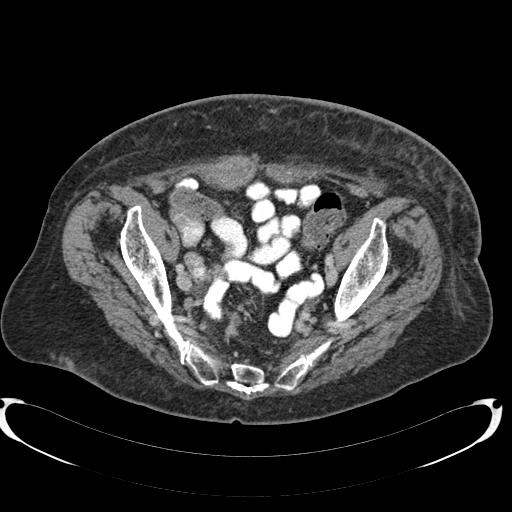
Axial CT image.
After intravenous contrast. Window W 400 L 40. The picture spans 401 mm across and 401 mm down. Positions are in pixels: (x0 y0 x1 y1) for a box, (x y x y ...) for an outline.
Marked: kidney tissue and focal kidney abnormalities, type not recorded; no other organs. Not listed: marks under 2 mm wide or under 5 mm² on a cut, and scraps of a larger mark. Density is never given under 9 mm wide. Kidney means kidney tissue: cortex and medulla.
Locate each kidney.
This slice is roughly 9 cm below the level of the kidneys and shows no kidney.
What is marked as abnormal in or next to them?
None.